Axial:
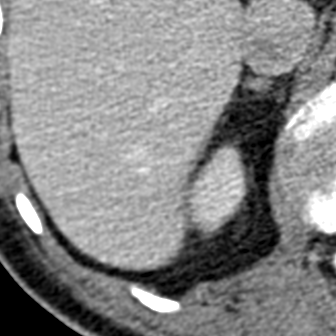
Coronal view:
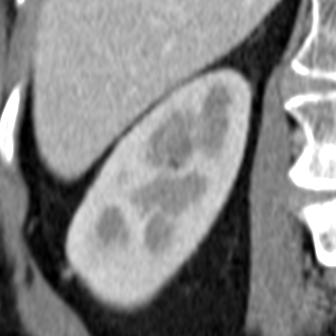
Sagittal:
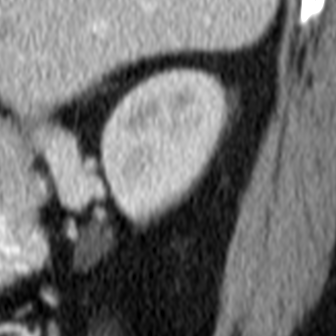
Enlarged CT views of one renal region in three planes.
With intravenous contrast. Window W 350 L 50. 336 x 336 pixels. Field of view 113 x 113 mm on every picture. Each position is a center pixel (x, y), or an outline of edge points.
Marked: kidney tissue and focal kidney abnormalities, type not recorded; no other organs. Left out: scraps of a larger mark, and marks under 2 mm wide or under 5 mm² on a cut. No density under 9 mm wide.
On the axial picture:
Right kidney tissue: outline (222, 149) (232, 149) (240, 158) (242, 162) (244, 189) (237, 203) (215, 227) (203, 227) (196, 218) (196, 185) (205, 168), at the level of its upper pole.
No focal lesion is recorded in the right kidney on this cut.
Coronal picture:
Right kidney tissue: outline (216, 69) (237, 69) (249, 87) (251, 96) (248, 132) (230, 186) (216, 215) (196, 245) (154, 292) (135, 301) (110, 301) (96, 291) (70, 263) (65, 244) (68, 240) (71, 227) (75, 222) (78, 213) (87, 201) (91, 191) (107, 170) (116, 150) (137, 123) (168, 96) (180, 91) (197, 79).
The right kidney shows no marked focal lesion here.
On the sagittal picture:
Right kidney tissue: outline (171, 69) (200, 69) (215, 85) (220, 99) (219, 127) (204, 153) (202, 170) (174, 199) (168, 203) (160, 204) (155, 208) (148, 208) (141, 215) (127, 215) (116, 199) (115, 189) (104, 154) (105, 128) (117, 114) (126, 98) (136, 87) (141, 86) (151, 78) (156, 78).
No focal lesion is recorded in the right kidney on this cut.